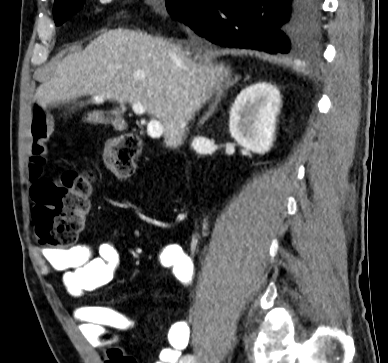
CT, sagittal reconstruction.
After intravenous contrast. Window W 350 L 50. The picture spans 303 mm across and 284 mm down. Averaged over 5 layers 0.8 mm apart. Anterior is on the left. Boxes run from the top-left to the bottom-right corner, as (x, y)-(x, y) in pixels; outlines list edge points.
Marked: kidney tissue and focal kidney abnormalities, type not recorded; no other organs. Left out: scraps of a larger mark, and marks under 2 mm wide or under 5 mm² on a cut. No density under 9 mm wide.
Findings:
The right renal parenchyma is at (227, 79)-(282, 156).
No focal abnormality is marked in the right kidney on this image.